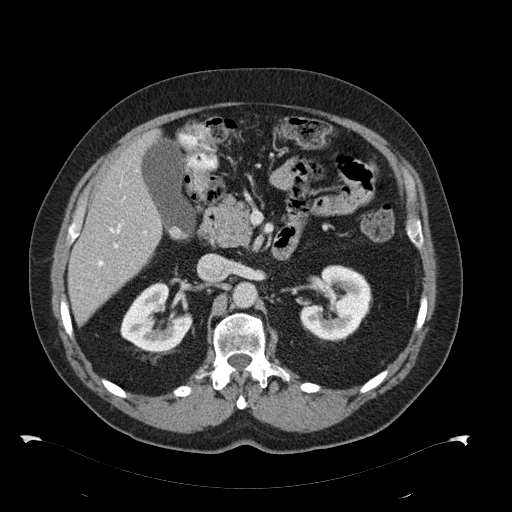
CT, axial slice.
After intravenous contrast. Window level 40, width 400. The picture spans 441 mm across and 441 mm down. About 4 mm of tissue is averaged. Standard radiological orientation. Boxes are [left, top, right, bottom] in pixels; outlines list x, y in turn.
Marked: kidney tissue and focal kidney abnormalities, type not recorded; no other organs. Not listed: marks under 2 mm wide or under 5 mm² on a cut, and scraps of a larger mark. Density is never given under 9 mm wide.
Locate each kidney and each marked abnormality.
Right kidney [119, 281, 194, 354], cut through its interpolar region. Left kidney tissue: [299, 264, 372, 342]; the slice crosses its interpolar region.
No focal abnormality is marked in either kidney on this image.